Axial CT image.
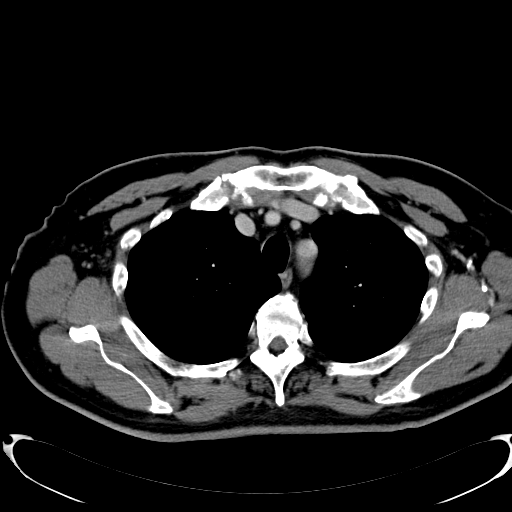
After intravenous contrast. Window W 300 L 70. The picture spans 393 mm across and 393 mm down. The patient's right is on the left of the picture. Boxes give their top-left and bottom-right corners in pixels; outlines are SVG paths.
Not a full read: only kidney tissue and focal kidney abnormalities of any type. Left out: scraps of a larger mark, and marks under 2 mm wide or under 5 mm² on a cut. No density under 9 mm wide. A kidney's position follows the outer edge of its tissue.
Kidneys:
The slice lies above the level of the kidneys, by roughly 24 cm; no kidney tissue is cut.